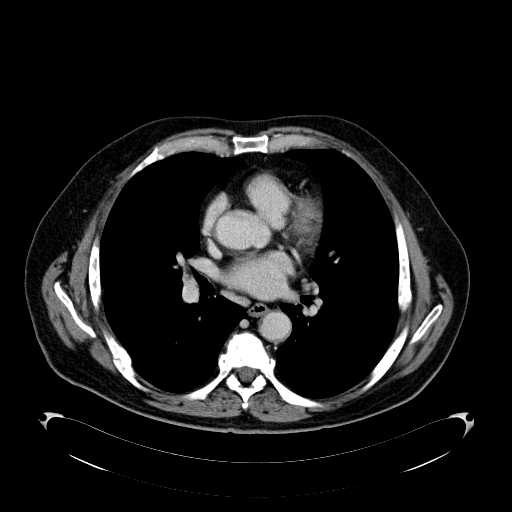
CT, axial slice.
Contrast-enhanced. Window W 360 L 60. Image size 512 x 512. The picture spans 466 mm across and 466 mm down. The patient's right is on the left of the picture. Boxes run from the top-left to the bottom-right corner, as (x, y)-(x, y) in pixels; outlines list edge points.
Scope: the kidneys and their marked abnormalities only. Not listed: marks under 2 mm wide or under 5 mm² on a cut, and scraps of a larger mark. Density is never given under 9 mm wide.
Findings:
No kidney is on this slice, which lies roughly 17 cm above the level of the kidneys.